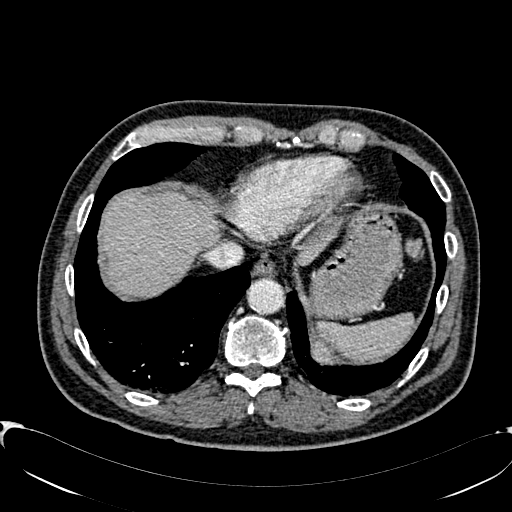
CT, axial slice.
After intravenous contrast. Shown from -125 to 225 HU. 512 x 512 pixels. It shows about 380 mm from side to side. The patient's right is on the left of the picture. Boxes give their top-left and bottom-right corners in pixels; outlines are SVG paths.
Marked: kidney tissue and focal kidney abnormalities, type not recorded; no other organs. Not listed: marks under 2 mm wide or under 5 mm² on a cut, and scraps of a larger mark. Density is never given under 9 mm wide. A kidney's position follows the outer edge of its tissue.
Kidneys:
No kidney is on this slice, which lies roughly 5 cm above the level of the kidney.